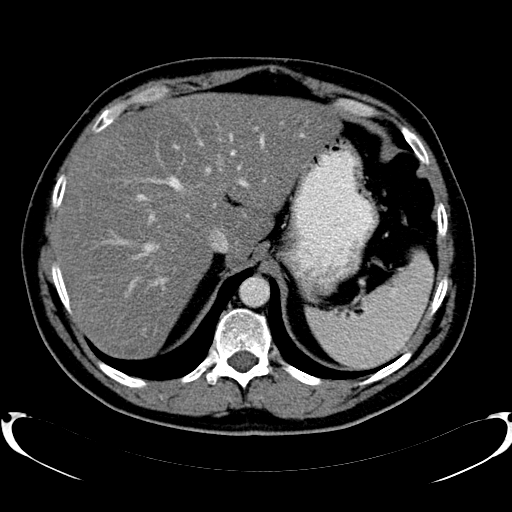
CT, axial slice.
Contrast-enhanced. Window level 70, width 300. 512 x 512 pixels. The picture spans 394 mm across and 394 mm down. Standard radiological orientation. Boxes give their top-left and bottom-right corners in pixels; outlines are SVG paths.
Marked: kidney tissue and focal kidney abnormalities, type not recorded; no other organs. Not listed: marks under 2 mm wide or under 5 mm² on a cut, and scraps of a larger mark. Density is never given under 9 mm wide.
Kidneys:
The slice lies above the level of the kidneys, by about 3 cm; no kidney tissue is cut.